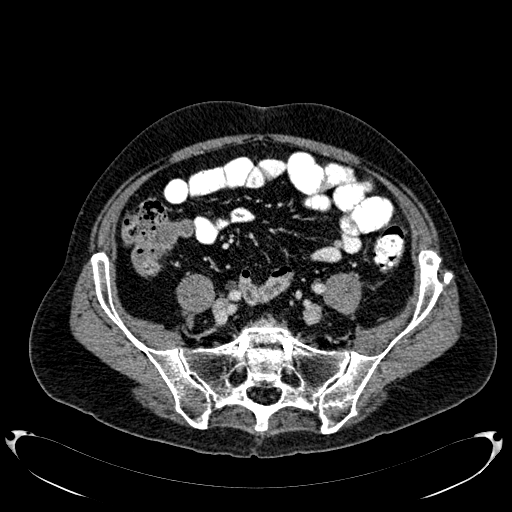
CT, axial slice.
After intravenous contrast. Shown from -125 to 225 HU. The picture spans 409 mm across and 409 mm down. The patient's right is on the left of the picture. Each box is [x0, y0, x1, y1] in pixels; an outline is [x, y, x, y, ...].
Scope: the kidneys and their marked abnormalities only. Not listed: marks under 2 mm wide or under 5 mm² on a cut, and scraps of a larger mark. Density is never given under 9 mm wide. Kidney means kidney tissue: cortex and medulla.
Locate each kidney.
The slice lies below the level of the kidneys, by about 8 cm; no kidney tissue is cut.
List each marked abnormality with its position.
None.